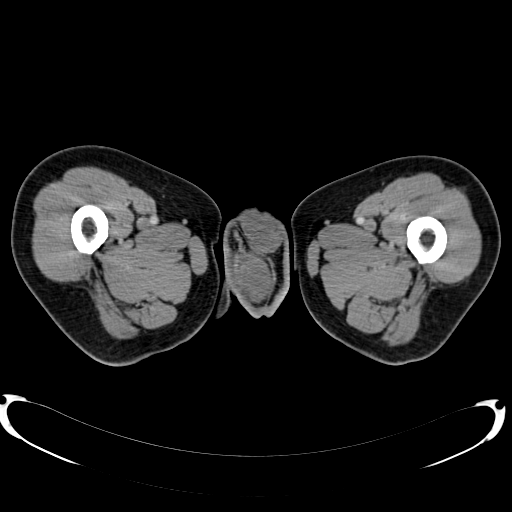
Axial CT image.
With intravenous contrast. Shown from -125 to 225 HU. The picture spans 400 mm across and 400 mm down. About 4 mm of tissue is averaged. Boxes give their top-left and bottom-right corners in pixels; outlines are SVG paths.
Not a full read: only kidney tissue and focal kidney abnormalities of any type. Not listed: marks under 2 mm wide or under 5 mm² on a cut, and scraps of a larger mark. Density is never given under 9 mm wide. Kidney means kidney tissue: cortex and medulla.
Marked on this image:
No kidney is on this slice, which lies about 29 cm below the level of the kidneys.